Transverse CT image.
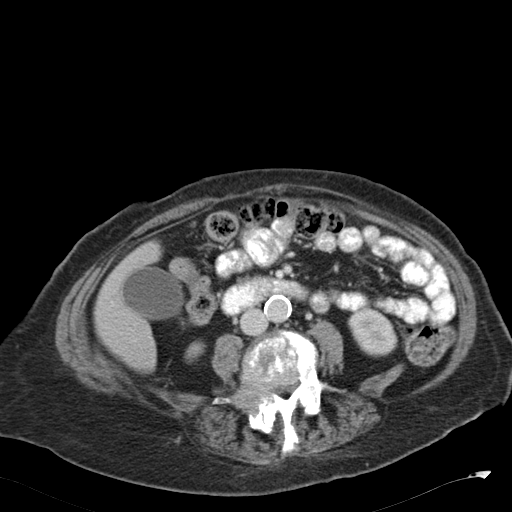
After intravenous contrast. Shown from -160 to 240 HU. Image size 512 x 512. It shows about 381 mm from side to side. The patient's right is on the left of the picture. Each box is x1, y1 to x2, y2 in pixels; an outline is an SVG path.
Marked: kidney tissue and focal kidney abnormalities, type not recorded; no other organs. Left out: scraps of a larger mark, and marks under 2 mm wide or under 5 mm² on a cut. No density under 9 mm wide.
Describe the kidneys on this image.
The right renal parenchyma is at x1=184 y1=339 x2=204 y2=360. Left kidney tissue: x1=348 y1=308 x2=398 y2=358; the slice crosses its lower pole.
No abnormality is recorded in either kidney on this cut.